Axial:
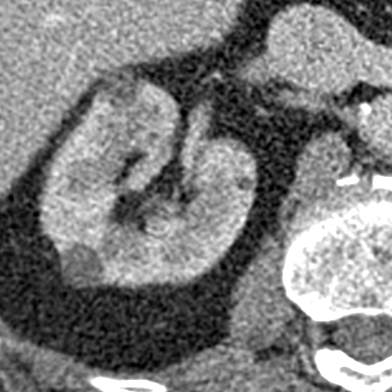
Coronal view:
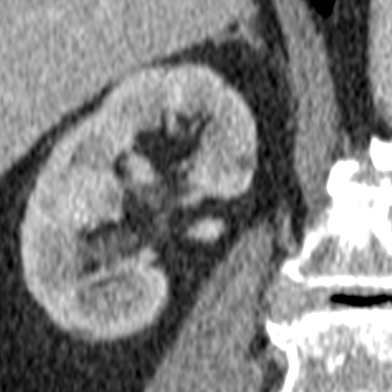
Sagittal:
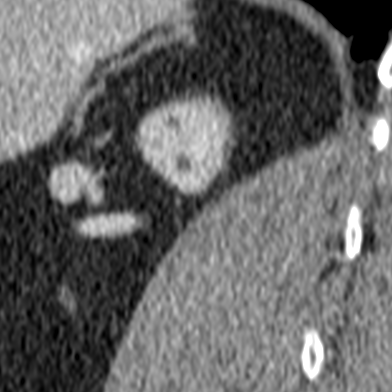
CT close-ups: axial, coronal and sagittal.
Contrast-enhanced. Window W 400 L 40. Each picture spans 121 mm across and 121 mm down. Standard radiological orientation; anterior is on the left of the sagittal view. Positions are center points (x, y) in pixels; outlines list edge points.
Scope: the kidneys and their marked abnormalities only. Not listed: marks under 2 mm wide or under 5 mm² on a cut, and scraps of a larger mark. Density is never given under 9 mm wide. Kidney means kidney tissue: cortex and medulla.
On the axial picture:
Right kidney tissue: outline (143, 85) (156, 87) (163, 94) (167, 95) (172, 103) (173, 114) (175, 116) (175, 130) (173, 132) (175, 140) (159, 153) (134, 155) (125, 162) (117, 183) (117, 200) (114, 205) (114, 217) (119, 226) (134, 224) (141, 228) (159, 216) (174, 214) (179, 211) (195, 189) (195, 180) (198, 176) (198, 170) (195, 164) (198, 156) (206, 148) (209, 148) (220, 140) (229, 140) (240, 148) (243, 148) (248, 155) (251, 155) (251, 161) (256, 166) (255, 178) (242, 176) (238, 181) (240, 188) (245, 190) (256, 188) (253, 206) (246, 215) (246, 223) (241, 233) (231, 243) (228, 251) (200, 279) (185, 284) (117, 284) (115, 282) (104, 282) (102, 256) (97, 249) (90, 244) (76, 244) (59, 253) (46, 228) (46, 218) (44, 216) (46, 182) (49, 179) (51, 162) (56, 157) (62, 143) (79, 124) (97, 98) (116, 112) (120, 113) (128, 110) (134, 104) (142, 91).
[{"finding": "focal abnormality", "kidney": "right", "site": "posterolateral part", "size": "16 mm", "density": "attenuation near 15 HU, hypodense to the adjacent parenchyma (110 HU)", "location": "center (81, 265)"},
{"finding": "focal abnormality", "kidney": "right", "site": "anterior part", "size": "14 mm", "density": "attenuation near 20 HU, darker than the nearby kidney tissue (about 90 HU)", "location": "center (120, 90)"},
{"finding": "focal abnormality", "kidney": "right", "notes": "seen only at its margin on this cut", "location": "center (175, 250)"},
{"finding": "focal abnormality", "kidney": "right", "site": "medial part", "size": "6 mm", "location": "center (247, 183)"}]
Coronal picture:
Right kidney tissue: outline (196, 63) (205, 64) (228, 82) (253, 118) (256, 128) (256, 149) (252, 155) (244, 155) (238, 158) (238, 167) (240, 169) (252, 170) (251, 182) (236, 199) (207, 199) (197, 191) (194, 178) (199, 141) (197, 127) (194, 123) (179, 122) (158, 132) (137, 137) (115, 167) (114, 184) (105, 196) (102, 216) (94, 224) (76, 231) (83, 263) (82, 272) (79, 274) (100, 275) (101, 269) (114, 268) (118, 264) (120, 254) (140, 254) (159, 271) (164, 281) (162, 304) (159, 313) (144, 327) (119, 338) (92, 338) (78, 335) (62, 327) (47, 314) (26, 285) (21, 265) (19, 232) (26, 220) (29, 195) (62, 137) (94, 111) (118, 83) (138, 72) (148, 69) (172, 69) (188, 67).
[{"finding": "focal abnormality", "kidney": "right", "site": "medial part", "size": "7 mm", "location": "center (247, 162)"}]
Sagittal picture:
Right kidney tissue: outline (169, 107) (212, 107) (217, 111) (228, 131) (229, 145) (223, 165) (209, 182) (196, 192) (183, 190) (175, 184) (156, 168) (151, 163) (150, 158) (142, 152) (141, 137) (148, 121) (155, 112).
[{"finding": "focal abnormality", "kidney": "right", "notes": "smaller than 5 mm in this plane", "location": "center (172, 124)"},
{"finding": "focal abnormality", "kidney": "right", "size": "5 mm", "location": "center (183, 162)"}]
The focal abnormality at center (247, 183) (axial), center (247, 162) (coronal) and center (183, 162) (sagittal) is one and the same: right kidney, medial upper third, 6 mm wide, 4 mm deep and 6 mm tall on these cuts.